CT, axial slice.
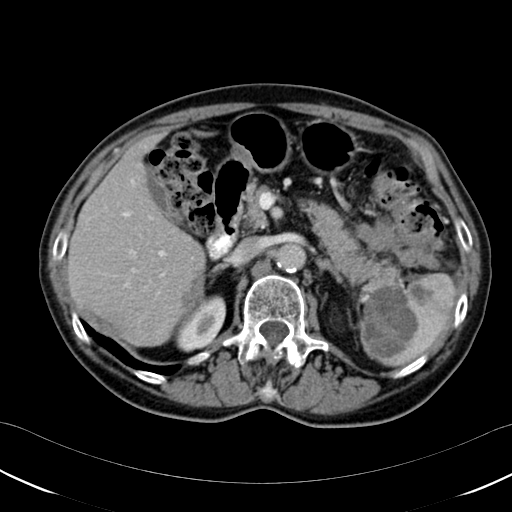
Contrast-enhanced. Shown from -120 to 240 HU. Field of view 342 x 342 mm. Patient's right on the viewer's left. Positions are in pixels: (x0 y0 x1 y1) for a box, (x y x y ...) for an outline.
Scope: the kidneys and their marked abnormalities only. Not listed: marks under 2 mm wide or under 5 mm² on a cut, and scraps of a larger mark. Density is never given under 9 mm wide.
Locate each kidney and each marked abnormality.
Right kidney tissue: (175 296 228 352), cut through its upper pole. The left kidney ends at about this level.
No focal lesion is recorded in the right kidney on this cut.